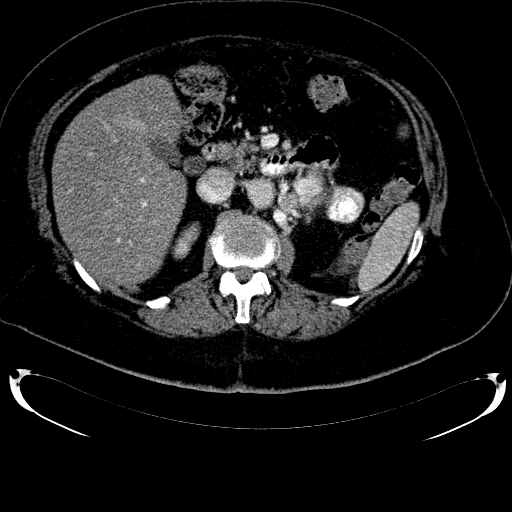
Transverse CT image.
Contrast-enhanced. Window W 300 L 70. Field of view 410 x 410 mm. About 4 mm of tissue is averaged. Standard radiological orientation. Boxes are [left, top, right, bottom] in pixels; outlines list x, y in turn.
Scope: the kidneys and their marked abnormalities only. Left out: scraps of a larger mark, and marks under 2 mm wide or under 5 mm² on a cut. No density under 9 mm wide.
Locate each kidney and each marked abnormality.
Right kidney tissue: [172, 223, 201, 258]. No left kidney on this image.
The right kidney shows no marked lesion here.